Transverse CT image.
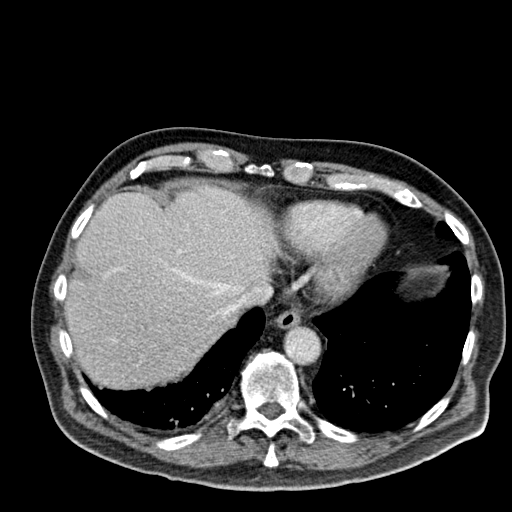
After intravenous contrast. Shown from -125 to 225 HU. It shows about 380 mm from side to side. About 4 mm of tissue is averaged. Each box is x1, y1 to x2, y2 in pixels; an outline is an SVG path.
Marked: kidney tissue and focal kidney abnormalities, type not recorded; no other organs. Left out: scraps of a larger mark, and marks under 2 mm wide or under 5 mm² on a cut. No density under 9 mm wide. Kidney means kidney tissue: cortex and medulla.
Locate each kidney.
The slice lies above the level of the kidney, by roughly 6 cm; no kidney tissue is cut.
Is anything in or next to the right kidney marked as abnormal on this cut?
No.
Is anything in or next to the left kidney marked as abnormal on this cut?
No.